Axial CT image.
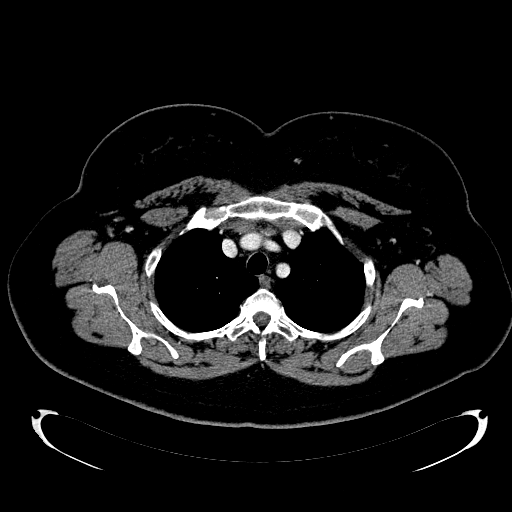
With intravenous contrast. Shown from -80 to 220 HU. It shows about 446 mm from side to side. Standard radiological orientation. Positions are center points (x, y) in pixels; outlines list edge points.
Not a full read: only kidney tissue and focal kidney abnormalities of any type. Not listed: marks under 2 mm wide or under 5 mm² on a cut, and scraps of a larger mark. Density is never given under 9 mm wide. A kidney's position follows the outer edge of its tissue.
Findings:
The slice lies above the level of the kidneys, by roughly 22 cm; no kidney tissue is cut.